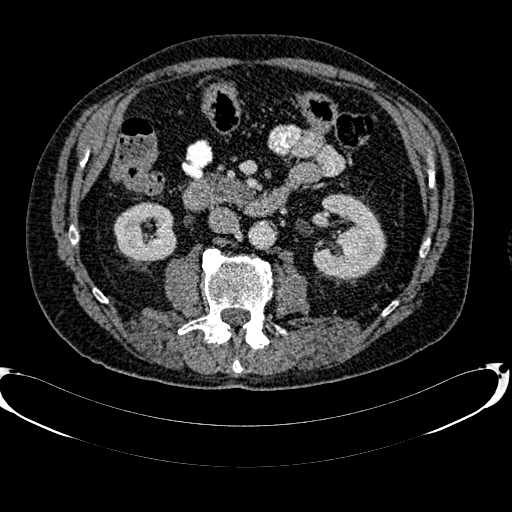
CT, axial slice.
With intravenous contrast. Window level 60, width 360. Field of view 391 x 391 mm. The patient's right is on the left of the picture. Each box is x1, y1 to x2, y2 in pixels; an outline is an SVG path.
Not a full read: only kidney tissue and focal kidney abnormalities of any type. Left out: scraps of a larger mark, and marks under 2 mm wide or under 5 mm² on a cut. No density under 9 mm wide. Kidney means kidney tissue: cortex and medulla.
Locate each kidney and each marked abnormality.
Right kidney tissue: outline M143 203L163 205L161 206L166 208L173 216L172 229L176 237V243L173 253L169 257L157 259L156 261L140 262L127 257L119 249L117 237L115 236L114 232L115 223L117 222L119 216L122 213L130 210L132 207L138 206L139 204Z. Left kidney tissue: outline M330 195H343L346 196L348 199L356 200L357 202L364 204L375 215L378 223L380 224L382 233L384 234V254L382 255L377 265L367 275L361 276L360 278L343 279L338 278L337 276L326 275L324 272H322L319 268L314 265L313 255L316 251L329 250L332 254L337 255L338 257L341 254L342 248L338 245L339 236L340 234L349 231L355 226V224L352 223L350 220L343 219L342 217L326 210L322 206V200Z, at the level of its mid portion.
No lesion is recorded in either kidney on this cut.